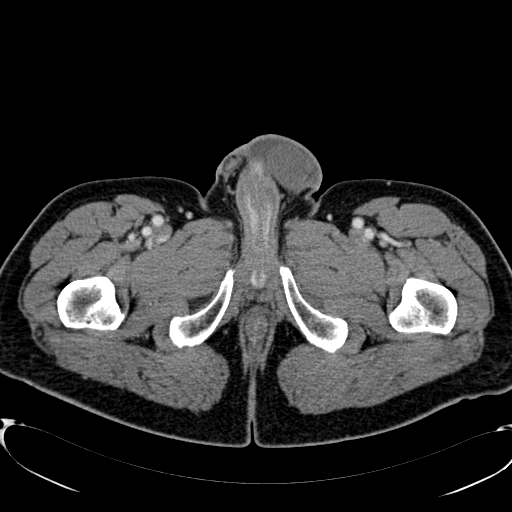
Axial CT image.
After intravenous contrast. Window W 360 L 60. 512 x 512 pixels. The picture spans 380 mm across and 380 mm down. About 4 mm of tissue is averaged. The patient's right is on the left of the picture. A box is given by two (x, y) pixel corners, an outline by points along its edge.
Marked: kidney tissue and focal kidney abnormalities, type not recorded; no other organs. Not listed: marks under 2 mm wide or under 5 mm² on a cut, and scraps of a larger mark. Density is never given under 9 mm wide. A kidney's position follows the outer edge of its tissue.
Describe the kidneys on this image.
The slice lies below the level of the kidney, by about 24 cm; no kidney tissue is cut.